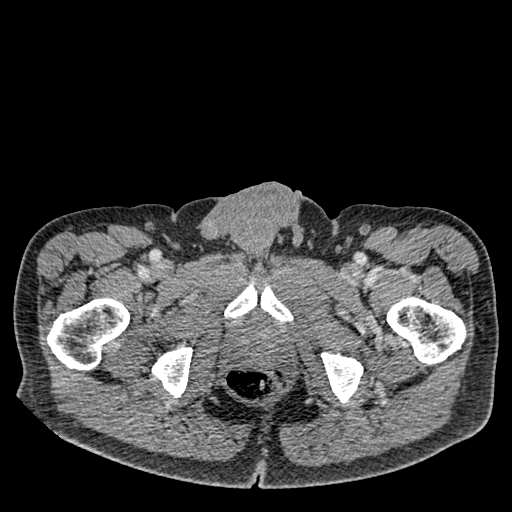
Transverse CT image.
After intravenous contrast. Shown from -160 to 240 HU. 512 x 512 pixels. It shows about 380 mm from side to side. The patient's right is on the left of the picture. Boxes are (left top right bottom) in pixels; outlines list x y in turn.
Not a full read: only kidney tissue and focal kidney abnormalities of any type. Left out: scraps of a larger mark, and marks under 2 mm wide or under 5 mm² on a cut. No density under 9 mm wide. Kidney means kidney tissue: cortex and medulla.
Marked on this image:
This slice is roughly 20 cm below the level of the kidney and shows no kidney.